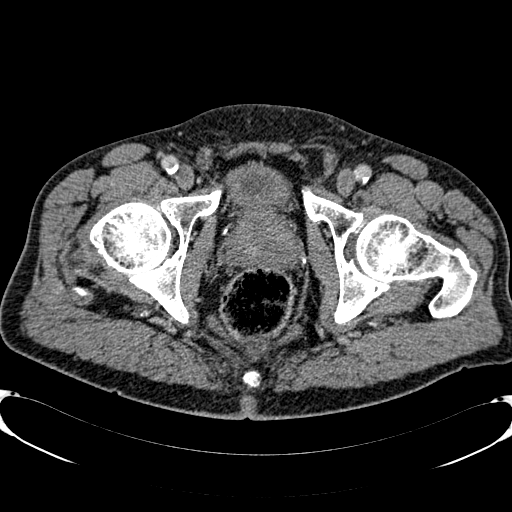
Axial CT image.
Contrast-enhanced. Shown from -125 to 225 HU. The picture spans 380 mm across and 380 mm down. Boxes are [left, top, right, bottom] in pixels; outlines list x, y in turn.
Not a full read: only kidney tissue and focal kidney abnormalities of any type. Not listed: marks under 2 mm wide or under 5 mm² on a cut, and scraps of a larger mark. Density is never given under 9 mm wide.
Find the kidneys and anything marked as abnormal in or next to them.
No kidney is on this slice, which lies roughly 17 cm below the level of the kidneys.